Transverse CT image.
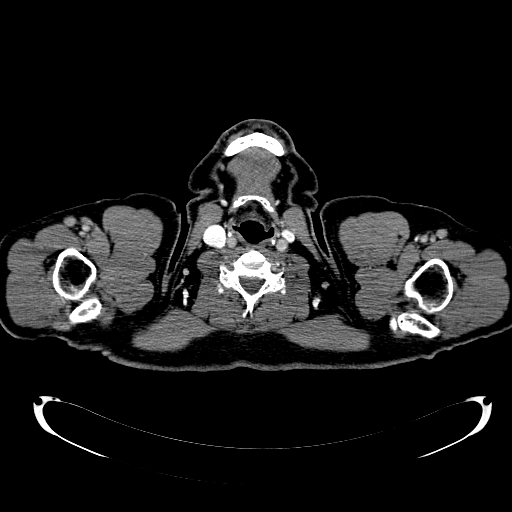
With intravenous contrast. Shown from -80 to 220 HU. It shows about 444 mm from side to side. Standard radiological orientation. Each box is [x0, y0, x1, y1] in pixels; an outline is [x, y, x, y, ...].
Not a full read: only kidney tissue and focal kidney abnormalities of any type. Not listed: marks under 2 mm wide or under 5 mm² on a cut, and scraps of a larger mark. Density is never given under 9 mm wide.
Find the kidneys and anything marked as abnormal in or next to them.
The slice lies above the level of the kidneys, by roughly 33 cm; no kidney tissue is cut.